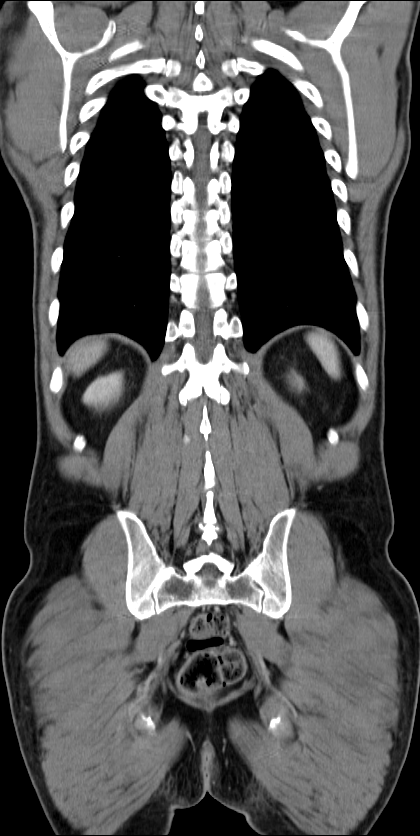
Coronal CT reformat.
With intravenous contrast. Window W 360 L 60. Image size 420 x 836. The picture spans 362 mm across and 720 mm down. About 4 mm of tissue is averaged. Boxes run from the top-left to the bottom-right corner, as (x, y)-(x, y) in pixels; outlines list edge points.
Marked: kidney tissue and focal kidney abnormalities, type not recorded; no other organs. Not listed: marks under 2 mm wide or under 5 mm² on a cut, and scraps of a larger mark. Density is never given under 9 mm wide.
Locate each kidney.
Right kidney tissue: (83, 372)-(124, 408). Left kidney tissue: (294, 376)-(304, 389).
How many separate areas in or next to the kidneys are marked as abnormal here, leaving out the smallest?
None.
No lesion is recorded in either kidney on this cut.